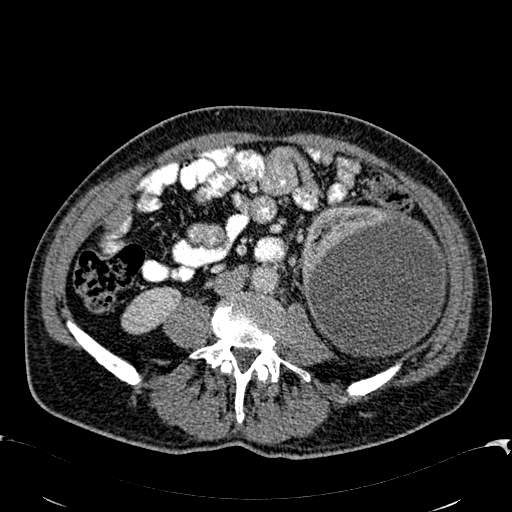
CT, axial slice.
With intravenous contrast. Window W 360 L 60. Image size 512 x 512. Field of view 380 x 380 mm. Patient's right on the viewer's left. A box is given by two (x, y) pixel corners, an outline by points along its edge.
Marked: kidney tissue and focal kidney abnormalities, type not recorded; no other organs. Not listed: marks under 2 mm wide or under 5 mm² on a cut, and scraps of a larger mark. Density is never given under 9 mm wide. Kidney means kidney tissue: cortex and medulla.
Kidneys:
Right kidney tissue: (119, 286)-(183, 336), at the level of its lower third. Left kidney tissue: outline (338, 208) (376, 209) (387, 211) (397, 217) (371, 224) (356, 231) (320, 256) (318, 261) (313, 266) (312, 274) (309, 280) (309, 301) (314, 309) (316, 317) (315, 323) (307, 308) (302, 289) (302, 271) (305, 263) (307, 237) (313, 225) (324, 212).
- 111 by 99 mm focal abnormality of the left kidney, outline (400, 216) (428, 228) (442, 249) (445, 262) (445, 296) (444, 305) (436, 324) (429, 334) (421, 342) (410, 348) (395, 353) (385, 355) (356, 355) (339, 350) (338, 347) (331, 342) (329, 337) (317, 326) (314, 310) (309, 302) (309, 279) (312, 273) (313, 265) (322, 253) (338, 244) (355, 231) (370, 224); mean about 15 HU, close to water in density, hypodense to the adjacent parenchyma (85 HU).
The right kidney shows no marked focal abnormality here.